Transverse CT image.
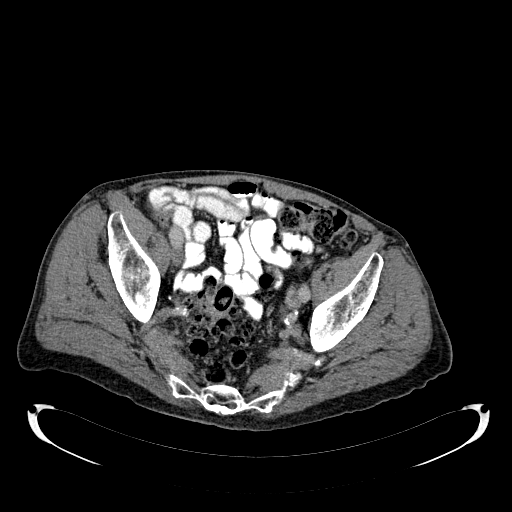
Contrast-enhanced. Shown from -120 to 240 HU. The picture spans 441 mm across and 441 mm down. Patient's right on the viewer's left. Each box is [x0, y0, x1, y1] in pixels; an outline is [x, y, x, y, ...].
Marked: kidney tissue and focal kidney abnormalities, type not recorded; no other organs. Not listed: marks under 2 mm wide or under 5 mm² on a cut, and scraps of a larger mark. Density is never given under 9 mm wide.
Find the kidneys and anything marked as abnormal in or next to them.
The slice lies below the level of the kidneys, by about 8 cm; no kidney tissue is cut.